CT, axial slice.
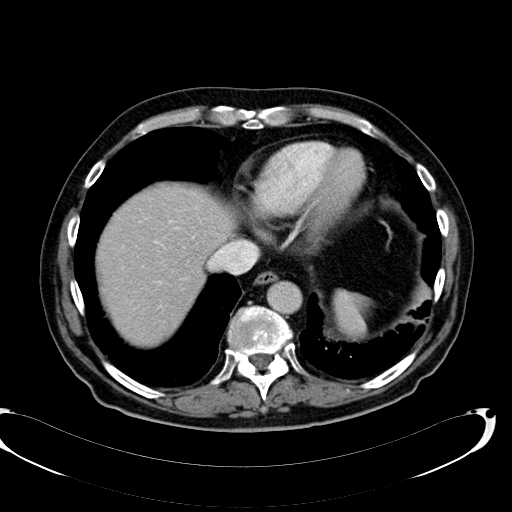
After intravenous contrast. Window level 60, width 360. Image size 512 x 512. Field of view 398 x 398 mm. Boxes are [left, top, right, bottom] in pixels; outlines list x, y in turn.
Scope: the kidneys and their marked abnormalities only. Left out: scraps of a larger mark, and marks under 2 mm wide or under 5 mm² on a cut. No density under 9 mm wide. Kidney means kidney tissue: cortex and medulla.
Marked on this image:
The slice lies above the level of the kidneys, by about 6 cm; no kidney tissue is cut.